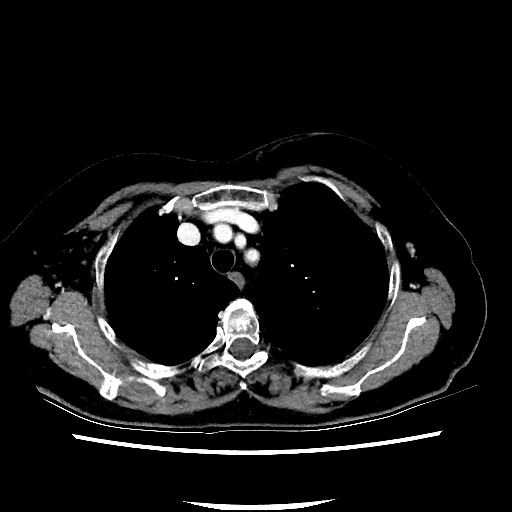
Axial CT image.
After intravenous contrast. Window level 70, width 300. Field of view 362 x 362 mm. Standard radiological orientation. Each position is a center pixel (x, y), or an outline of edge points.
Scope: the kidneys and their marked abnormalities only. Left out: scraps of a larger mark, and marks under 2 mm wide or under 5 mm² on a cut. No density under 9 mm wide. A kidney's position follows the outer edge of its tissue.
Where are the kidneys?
This slice is about 21 cm above the level of the kidneys and shows no kidney.
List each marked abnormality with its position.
None.